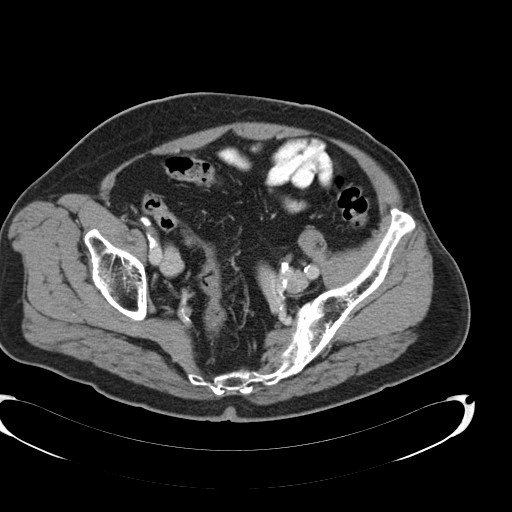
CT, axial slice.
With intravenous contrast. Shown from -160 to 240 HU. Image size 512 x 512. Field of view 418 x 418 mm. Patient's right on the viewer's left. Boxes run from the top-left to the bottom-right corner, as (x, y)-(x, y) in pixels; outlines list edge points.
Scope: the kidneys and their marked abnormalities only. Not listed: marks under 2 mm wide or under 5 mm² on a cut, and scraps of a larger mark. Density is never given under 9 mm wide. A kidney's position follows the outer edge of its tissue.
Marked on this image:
This slice is about 10 cm below the level of the kidneys and shows no kidney.